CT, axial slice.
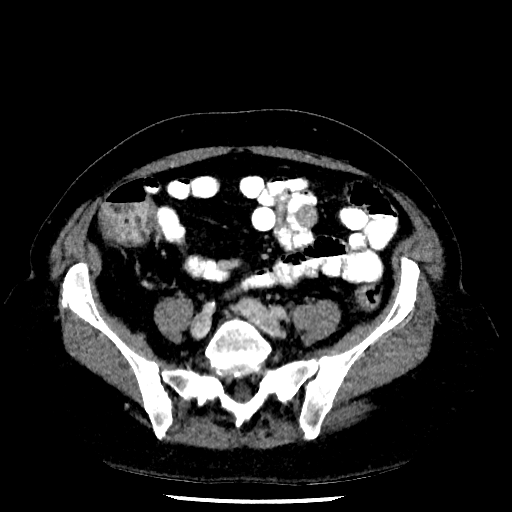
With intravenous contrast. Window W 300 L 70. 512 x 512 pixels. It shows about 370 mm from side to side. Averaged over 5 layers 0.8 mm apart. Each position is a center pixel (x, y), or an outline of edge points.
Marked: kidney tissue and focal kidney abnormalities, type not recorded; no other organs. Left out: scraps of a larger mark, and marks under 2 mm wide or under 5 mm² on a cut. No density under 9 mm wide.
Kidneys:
This slice is about 3 cm below the level of the kidneys and shows no kidney.